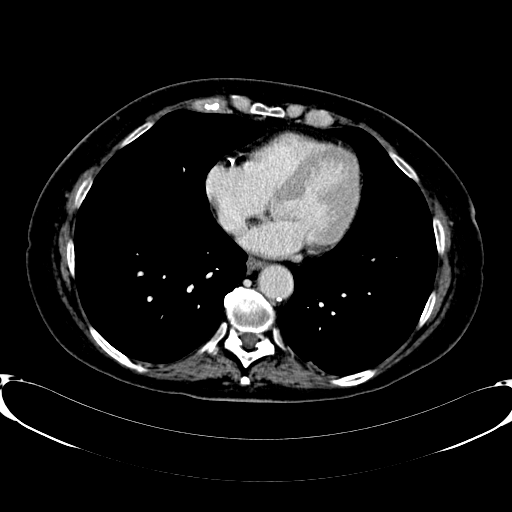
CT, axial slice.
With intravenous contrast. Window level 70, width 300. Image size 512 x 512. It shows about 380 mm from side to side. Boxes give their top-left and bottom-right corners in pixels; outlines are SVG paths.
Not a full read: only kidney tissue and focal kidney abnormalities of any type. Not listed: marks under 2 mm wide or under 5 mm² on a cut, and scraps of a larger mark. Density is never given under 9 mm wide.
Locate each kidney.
The slice lies above the level of the kidney, by about 12 cm; no kidney tissue is cut.
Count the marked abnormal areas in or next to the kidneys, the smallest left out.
None.